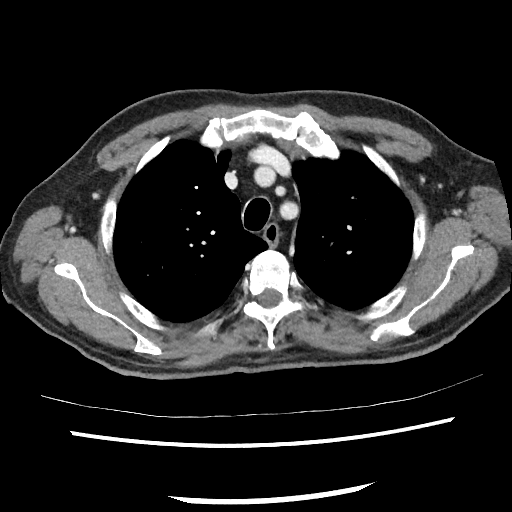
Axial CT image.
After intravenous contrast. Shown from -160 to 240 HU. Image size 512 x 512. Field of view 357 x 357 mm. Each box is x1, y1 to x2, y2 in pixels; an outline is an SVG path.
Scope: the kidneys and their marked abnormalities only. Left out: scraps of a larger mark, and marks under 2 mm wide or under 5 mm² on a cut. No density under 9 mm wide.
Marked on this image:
No kidney is on this slice, which lies about 20 cm above the level of the kidneys.